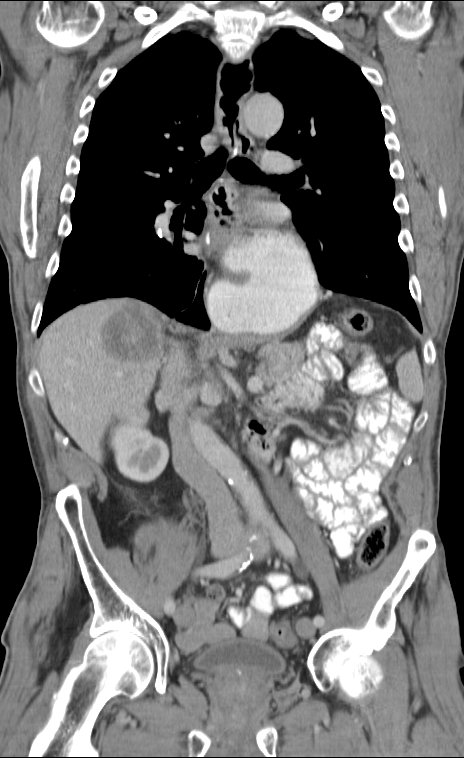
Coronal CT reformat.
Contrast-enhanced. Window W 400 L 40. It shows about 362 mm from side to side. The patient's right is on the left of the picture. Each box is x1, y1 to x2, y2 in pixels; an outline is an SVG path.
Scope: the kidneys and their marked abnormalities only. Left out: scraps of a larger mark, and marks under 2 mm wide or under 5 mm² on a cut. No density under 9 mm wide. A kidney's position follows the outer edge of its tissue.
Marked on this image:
Right kidney x1=109 y1=411 x2=171 y2=486. No left kidney on this image.
No focal lesion is recorded in the right kidney on this cut.